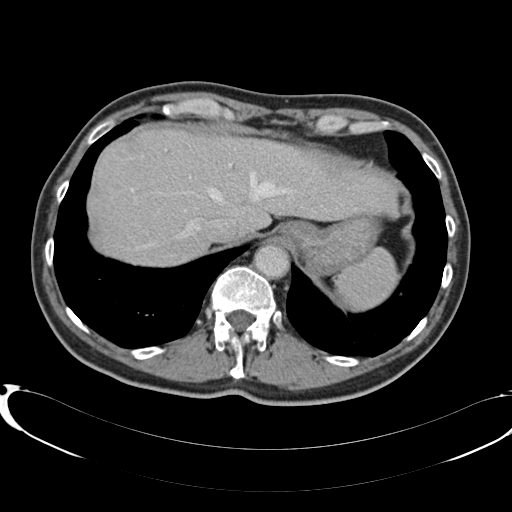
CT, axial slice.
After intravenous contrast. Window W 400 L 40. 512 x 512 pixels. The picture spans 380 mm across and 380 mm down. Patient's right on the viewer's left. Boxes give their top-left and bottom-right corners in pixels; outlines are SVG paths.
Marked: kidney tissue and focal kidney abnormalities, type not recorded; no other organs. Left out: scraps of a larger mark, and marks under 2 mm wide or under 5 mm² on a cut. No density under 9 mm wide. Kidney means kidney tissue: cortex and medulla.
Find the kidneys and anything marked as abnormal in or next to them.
This slice is roughly 7 cm above the level of the kidney and shows no kidney.